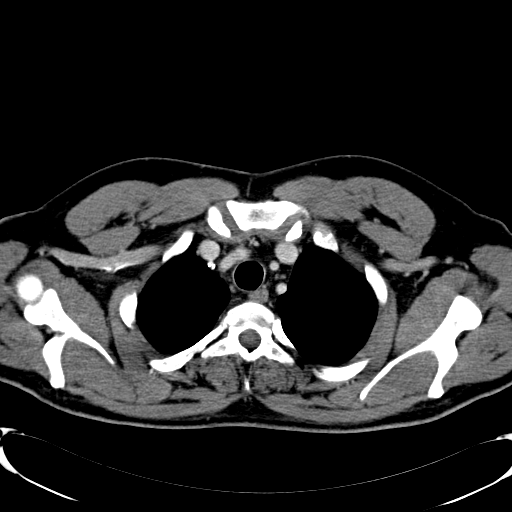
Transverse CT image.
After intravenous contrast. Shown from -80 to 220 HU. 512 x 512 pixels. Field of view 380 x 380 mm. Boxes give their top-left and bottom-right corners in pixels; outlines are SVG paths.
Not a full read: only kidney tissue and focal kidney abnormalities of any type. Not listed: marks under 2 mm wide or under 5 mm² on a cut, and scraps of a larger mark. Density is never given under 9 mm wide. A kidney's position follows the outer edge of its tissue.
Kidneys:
This slice is roughly 22 cm above the level of the kidneys and shows no kidney.